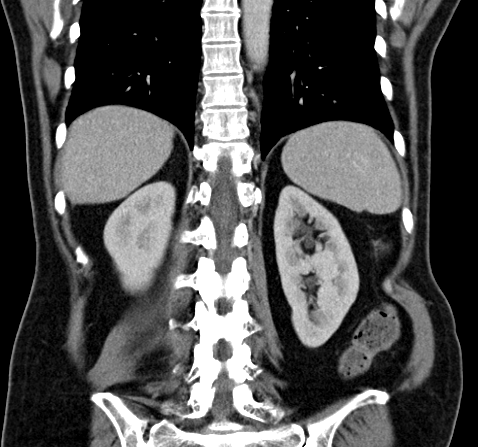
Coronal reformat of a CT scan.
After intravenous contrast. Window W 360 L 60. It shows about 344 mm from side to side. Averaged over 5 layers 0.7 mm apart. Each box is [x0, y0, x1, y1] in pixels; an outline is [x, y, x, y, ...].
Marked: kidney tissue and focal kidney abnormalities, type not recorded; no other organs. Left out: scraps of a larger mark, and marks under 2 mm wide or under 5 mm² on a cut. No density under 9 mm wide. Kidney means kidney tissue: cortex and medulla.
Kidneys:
Right kidney tissue: [102, 179, 178, 293]. The left renal parenchyma is at [272, 184, 362, 349].
The right kidney shows no marked focal abnormality here.